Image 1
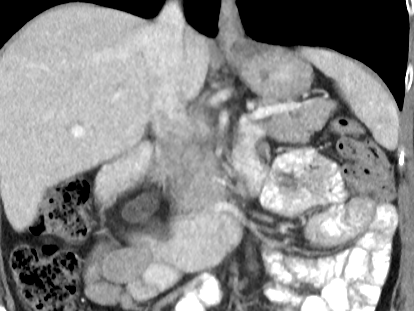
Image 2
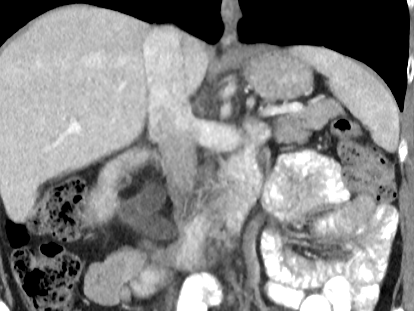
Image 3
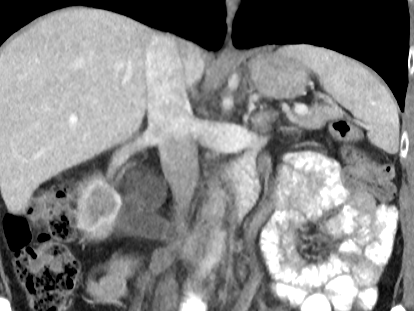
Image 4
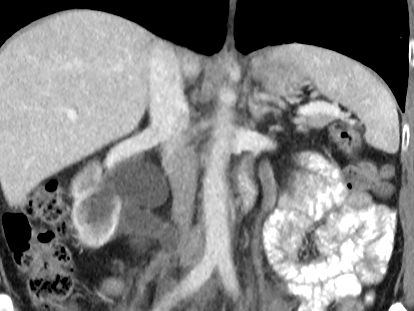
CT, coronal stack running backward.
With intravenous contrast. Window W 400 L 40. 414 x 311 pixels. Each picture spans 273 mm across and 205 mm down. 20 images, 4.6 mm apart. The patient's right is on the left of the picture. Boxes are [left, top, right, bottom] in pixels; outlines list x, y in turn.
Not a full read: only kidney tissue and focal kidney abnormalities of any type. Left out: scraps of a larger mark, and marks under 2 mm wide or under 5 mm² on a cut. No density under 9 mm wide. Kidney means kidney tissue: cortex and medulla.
The right kidney comes into view on image 2. Image 2: right kidney [85, 188, 119, 224]. No focal abnormality is marked on images 1 to 4.
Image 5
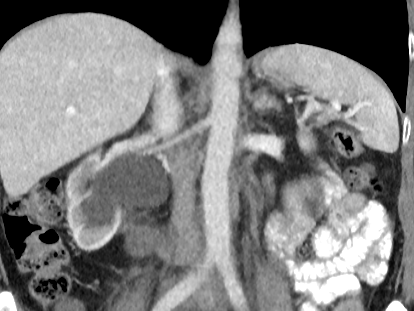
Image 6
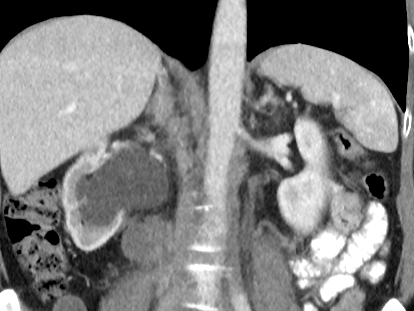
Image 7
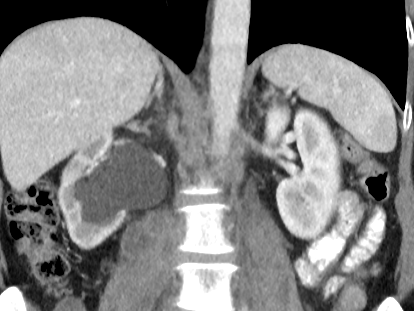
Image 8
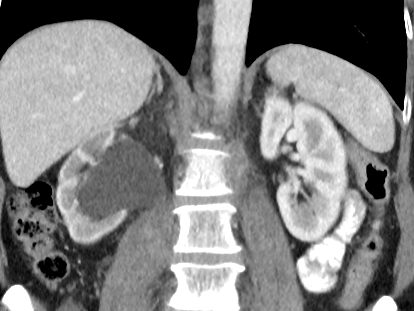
Left kidney: first seen on image 5. Image 7: right kidney [58, 129, 128, 251]. Images 5 to 8: no focal abnormality recorded.
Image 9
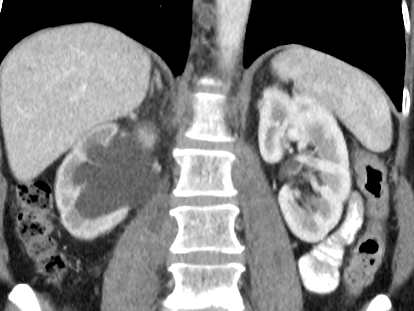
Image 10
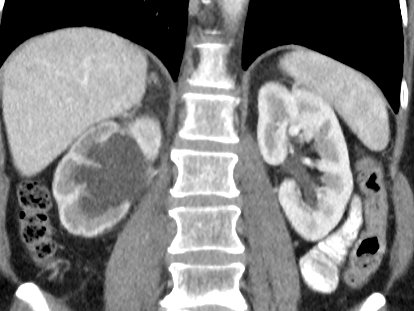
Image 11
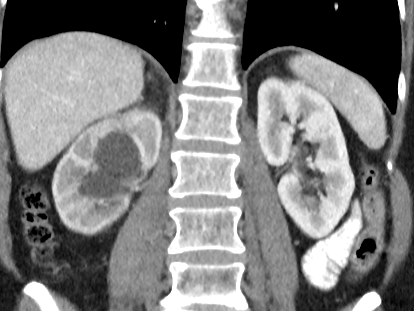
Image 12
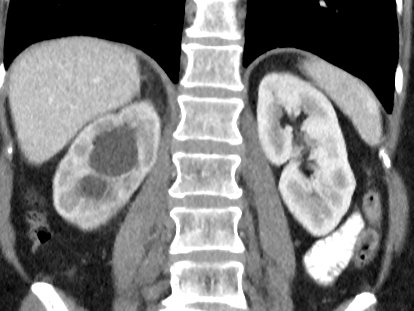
Image 12: right kidney [51, 100, 163, 232] and left kidney [255, 71, 358, 237]. No focal abnormality is marked on images 9 to 12.
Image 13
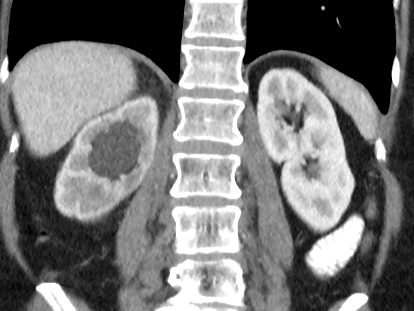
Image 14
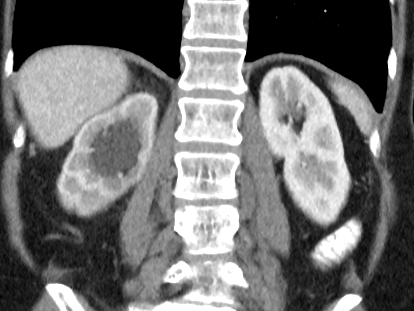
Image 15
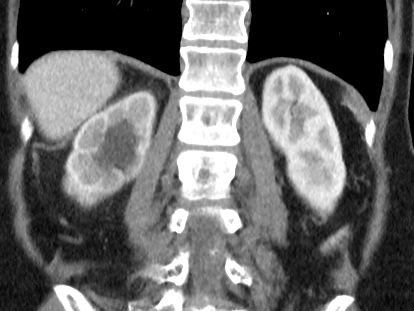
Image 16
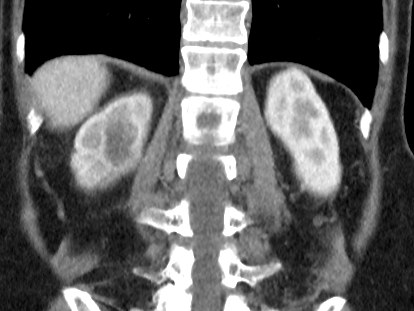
Image 15: right kidney [62, 88, 159, 208] and left kidney [260, 63, 348, 218]. No focal abnormality is marked on images 13 to 16.
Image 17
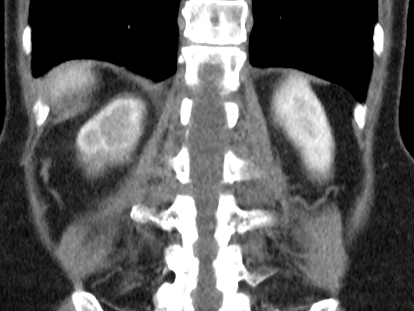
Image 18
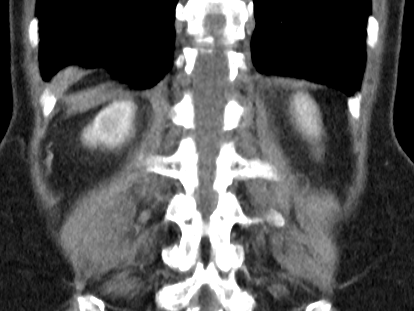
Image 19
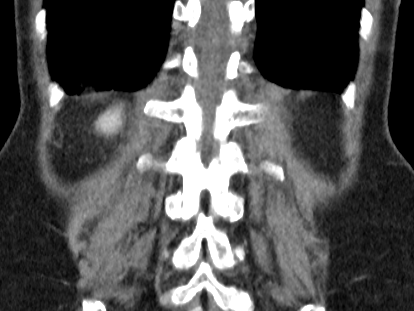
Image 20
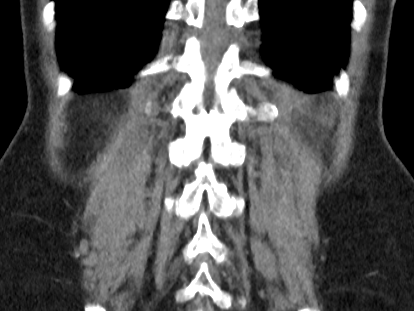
Images 17 to 20: no focal abnormality recorded. The left kidney ends on image 18. Right kidney: last seen on image 19.
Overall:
The right kidney measures about 12.5 cm from pole to pole (tissue volume about 130 mL), with no marked focal abnormalities.
Left kidney: about 12 cm long, about 180 mL of kidney tissue, no marked focal abnormalities.